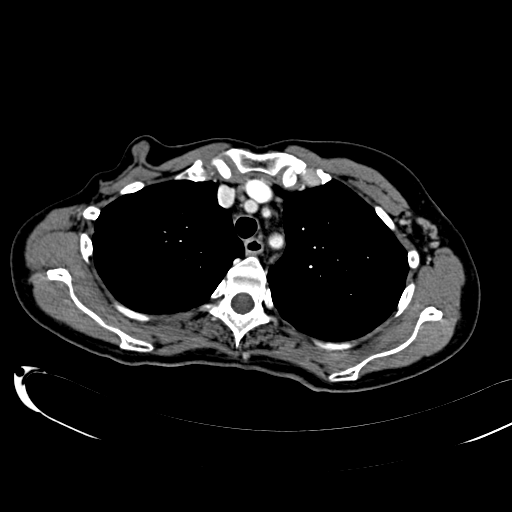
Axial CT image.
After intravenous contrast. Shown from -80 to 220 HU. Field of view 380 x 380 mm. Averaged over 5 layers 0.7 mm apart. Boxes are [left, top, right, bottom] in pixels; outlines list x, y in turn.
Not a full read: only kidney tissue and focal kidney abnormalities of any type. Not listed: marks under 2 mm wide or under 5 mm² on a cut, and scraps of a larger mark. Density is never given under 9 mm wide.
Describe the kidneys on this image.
The slice lies above the level of the kidneys, by about 18 cm; no kidney tissue is cut.